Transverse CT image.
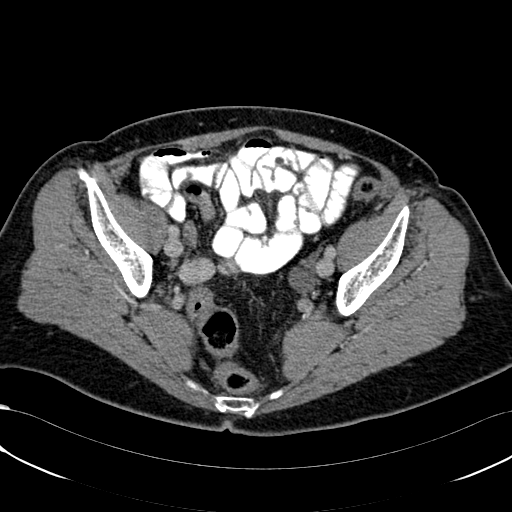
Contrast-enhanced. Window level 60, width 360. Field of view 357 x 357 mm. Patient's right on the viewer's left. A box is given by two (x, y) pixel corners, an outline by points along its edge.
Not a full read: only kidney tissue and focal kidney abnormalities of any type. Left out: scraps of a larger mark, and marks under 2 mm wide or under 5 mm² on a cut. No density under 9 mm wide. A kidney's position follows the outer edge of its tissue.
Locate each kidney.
This slice is about 8 cm below the level of the kidneys and shows no kidney.
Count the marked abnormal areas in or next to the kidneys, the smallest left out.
None.